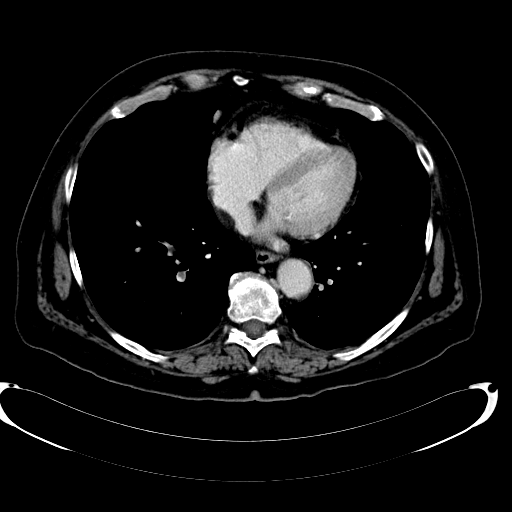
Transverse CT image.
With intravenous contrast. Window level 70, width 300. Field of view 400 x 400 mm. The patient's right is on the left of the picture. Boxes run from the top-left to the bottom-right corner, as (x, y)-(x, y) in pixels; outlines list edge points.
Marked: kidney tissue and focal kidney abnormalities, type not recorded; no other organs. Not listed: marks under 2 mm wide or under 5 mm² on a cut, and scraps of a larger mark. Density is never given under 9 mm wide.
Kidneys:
The slice lies above the level of the kidneys, by about 9 cm; no kidney tissue is cut.